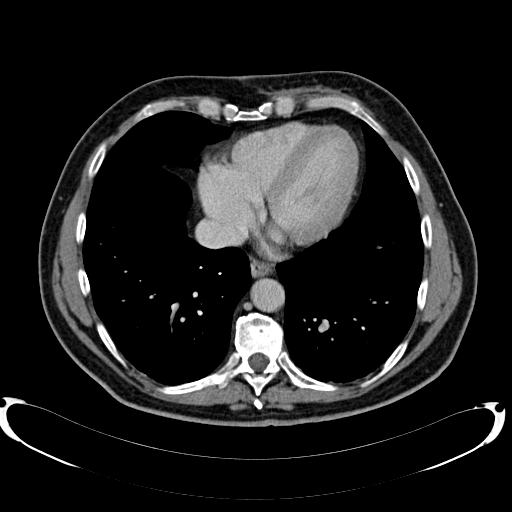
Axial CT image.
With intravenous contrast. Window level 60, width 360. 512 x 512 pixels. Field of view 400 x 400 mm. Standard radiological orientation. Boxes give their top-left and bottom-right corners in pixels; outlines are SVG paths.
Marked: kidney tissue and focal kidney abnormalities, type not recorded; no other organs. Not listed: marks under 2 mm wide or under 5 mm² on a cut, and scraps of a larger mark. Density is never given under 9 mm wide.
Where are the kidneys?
The slice lies above the level of the kidneys, by about 6 cm; no kidney tissue is cut.
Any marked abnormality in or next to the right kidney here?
No.
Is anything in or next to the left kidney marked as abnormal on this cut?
No.